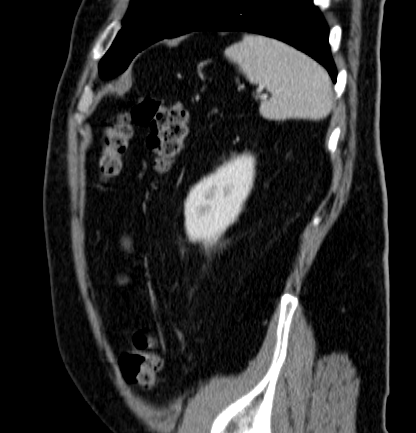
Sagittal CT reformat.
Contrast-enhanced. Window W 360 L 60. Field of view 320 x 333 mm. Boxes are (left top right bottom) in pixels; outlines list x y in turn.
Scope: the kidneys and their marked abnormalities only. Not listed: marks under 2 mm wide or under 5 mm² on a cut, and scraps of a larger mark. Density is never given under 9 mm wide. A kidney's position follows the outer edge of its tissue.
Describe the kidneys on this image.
Left kidney tissue: (184 154 256 244).
The left kidney shows no marked abnormality here.